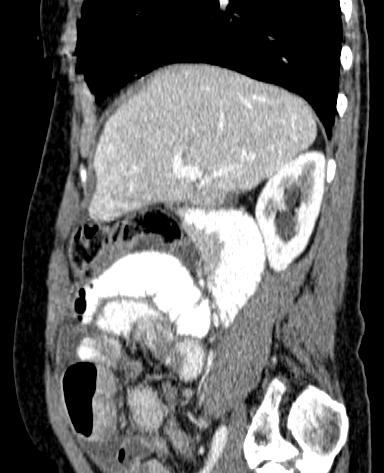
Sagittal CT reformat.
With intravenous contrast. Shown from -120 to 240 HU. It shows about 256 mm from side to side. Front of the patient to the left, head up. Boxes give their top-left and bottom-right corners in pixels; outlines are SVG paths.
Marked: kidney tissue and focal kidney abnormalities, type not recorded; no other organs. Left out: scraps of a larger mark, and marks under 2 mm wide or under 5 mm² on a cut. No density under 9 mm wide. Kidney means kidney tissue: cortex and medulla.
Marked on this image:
The right renal parenchyma is at x1=254 y1=149 x2=328 y2=272.
No lesion is recorded in the right kidney on this cut.